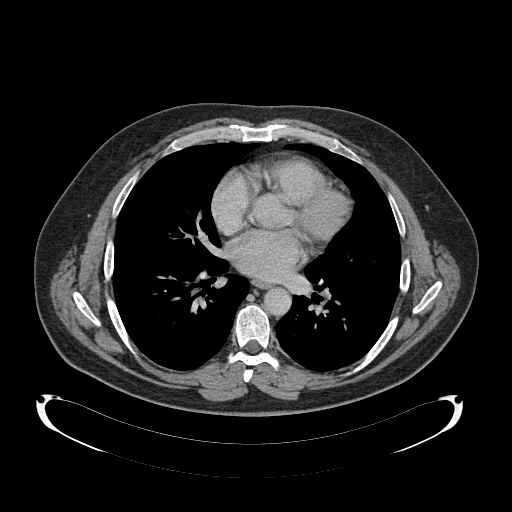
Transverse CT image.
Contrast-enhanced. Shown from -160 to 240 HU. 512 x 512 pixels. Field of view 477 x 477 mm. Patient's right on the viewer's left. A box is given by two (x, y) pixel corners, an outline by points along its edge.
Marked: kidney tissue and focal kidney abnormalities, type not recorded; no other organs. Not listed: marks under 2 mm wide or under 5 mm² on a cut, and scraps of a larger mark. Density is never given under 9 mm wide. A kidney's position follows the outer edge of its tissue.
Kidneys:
No kidney is on this slice, which lies roughly 12 cm above the level of the kidneys.